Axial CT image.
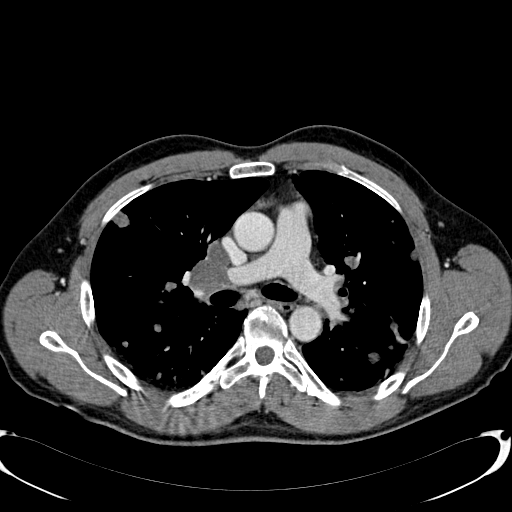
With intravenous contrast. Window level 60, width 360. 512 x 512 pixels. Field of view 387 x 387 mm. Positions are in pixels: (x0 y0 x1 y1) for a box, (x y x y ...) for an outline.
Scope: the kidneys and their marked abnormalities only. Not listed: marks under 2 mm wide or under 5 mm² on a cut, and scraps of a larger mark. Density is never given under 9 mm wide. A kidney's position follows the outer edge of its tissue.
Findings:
This slice is roughly 15 cm above the level of the kidney and shows no kidney.